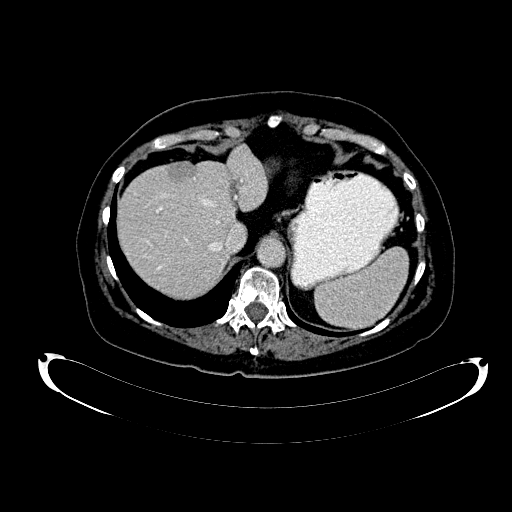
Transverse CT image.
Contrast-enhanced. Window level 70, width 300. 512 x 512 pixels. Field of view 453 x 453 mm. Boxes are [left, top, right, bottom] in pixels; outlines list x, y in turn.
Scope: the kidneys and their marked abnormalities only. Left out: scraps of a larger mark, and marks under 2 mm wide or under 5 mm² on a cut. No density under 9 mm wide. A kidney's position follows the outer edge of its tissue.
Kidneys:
No kidney is on this slice, which lies roughly 3 cm above the level of the kidneys.